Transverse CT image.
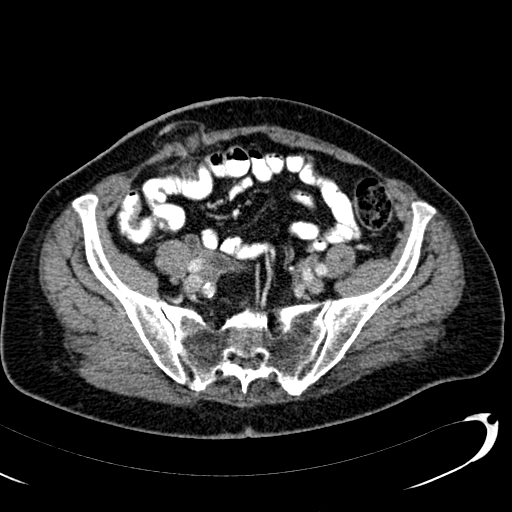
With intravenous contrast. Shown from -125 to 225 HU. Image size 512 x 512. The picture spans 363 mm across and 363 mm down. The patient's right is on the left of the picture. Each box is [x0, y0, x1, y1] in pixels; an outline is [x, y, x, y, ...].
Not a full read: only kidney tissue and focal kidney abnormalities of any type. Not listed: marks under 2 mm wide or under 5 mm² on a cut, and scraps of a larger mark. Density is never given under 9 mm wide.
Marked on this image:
No kidney is on this slice, which lies about 6 cm below the level of the kidneys.